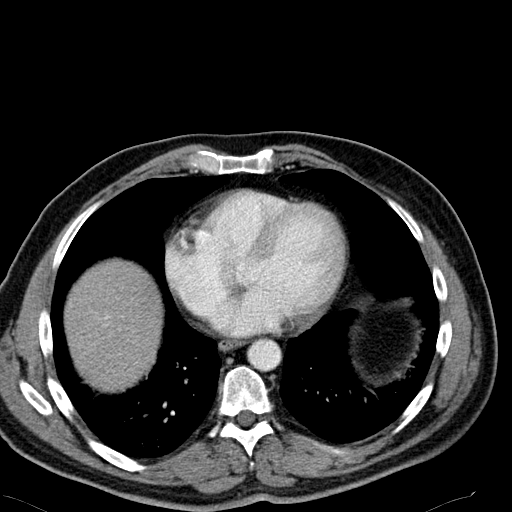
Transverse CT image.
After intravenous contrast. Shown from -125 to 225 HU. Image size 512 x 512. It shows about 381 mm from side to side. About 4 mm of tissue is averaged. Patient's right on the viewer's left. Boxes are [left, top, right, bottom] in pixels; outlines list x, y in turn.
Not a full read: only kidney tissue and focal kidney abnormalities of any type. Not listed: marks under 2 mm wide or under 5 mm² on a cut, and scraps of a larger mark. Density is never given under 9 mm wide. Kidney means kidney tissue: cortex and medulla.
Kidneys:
No kidney is on this slice, which lies roughly 9 cm above the level of the kidneys.